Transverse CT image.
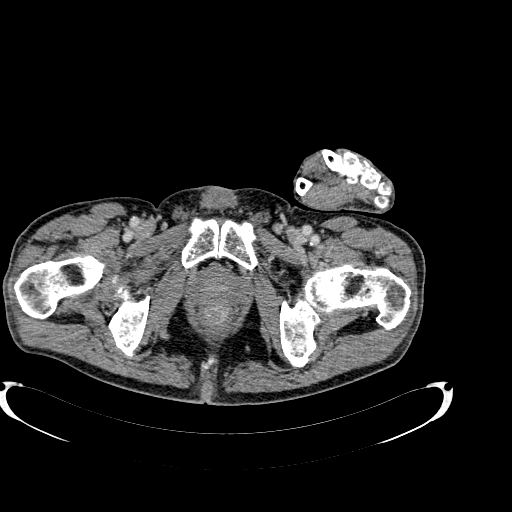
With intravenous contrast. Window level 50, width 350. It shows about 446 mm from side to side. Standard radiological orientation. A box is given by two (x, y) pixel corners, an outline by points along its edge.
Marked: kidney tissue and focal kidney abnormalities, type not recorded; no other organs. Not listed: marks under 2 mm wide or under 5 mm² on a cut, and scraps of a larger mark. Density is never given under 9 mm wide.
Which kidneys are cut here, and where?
No kidney is on this slice, which lies about 19 cm below the level of the kidneys.
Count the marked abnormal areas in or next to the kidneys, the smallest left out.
None.